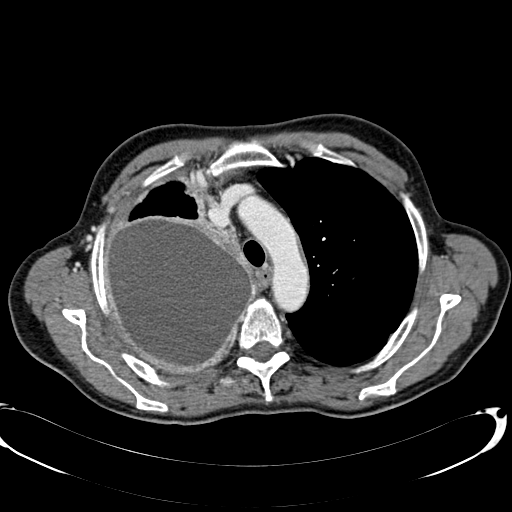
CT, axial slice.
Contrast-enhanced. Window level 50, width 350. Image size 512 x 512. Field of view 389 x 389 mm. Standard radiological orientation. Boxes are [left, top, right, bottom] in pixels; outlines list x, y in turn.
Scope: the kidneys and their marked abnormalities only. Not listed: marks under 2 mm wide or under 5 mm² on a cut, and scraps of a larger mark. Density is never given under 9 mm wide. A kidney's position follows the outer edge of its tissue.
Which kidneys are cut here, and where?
The slice lies above the level of the kidney, by about 21 cm; no kidney tissue is cut.
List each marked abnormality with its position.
None.